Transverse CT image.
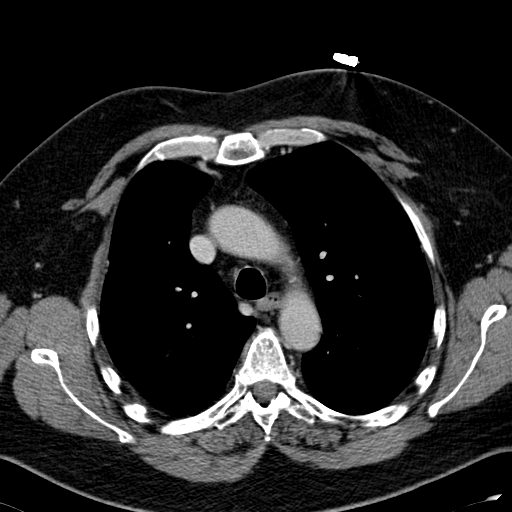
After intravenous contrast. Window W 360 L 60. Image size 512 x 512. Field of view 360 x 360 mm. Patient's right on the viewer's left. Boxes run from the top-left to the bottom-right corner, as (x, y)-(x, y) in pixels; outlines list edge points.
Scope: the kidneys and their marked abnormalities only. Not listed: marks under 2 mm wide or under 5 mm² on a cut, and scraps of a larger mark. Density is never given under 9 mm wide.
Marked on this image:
No kidney is on this slice, which lies roughly 19 cm above the level of the kidneys.